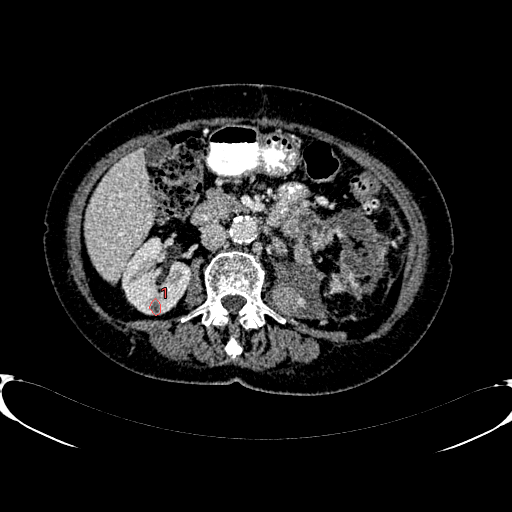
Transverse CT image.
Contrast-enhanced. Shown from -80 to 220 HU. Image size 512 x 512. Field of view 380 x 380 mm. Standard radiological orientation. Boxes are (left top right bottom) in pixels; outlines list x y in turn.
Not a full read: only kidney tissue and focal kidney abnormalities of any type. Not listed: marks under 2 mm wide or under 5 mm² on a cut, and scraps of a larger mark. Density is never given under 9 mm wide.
The right renal parenchyma is at (121 235 192 317). The left renal fossa holds no kidney.
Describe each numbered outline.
1. The right kidney has a focal abnormality of 10 x 6 mm, posterior part.